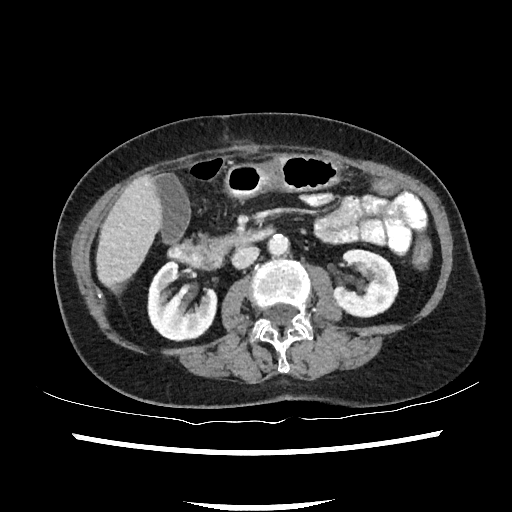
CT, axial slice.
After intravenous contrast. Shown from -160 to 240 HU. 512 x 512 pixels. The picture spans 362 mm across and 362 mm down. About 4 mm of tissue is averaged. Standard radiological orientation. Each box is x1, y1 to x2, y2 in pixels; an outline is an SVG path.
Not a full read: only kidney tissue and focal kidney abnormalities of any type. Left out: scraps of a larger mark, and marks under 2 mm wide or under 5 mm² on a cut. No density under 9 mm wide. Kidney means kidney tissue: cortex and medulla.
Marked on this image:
Right kidney tissue: outline M168 262H176L179 265V275L175 279L170 280L167 283L165 300L168 303L176 305L187 314H190L199 307L201 304V300L209 294L207 291L216 292L215 295L217 299V309L215 311V316L210 327L202 335L190 340H171L168 338H164L150 322L149 296L152 289V285L158 273L168 264Z; the slice crosses its mid portion. Left kidney tissue: outline M351 250H364L374 253L387 261L394 269V273L398 282L397 296L393 299L389 307L377 314L371 316L353 314L339 305L335 297L336 289L342 288L347 292L358 295L362 299L367 294L368 288L375 281L374 271L367 263H352L347 262L344 259V254L347 251Z; the slice crosses its mid portion.
No focal abnormality is marked in either kidney on this image.